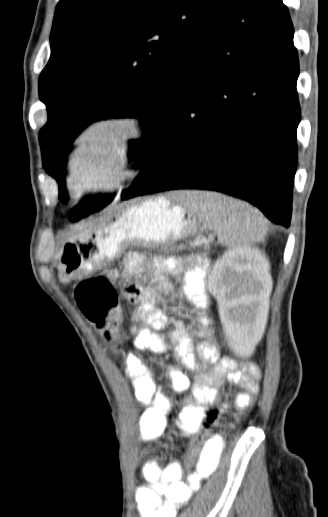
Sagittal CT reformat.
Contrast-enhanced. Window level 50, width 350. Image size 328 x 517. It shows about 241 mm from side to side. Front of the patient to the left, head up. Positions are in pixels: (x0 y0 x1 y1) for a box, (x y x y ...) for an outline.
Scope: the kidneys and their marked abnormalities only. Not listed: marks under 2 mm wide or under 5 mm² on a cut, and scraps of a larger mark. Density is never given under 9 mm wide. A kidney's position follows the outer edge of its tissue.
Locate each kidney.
Left kidney (205 244 274 360).
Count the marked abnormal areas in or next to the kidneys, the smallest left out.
None.
No focal abnormality is marked in the left kidney on this image.